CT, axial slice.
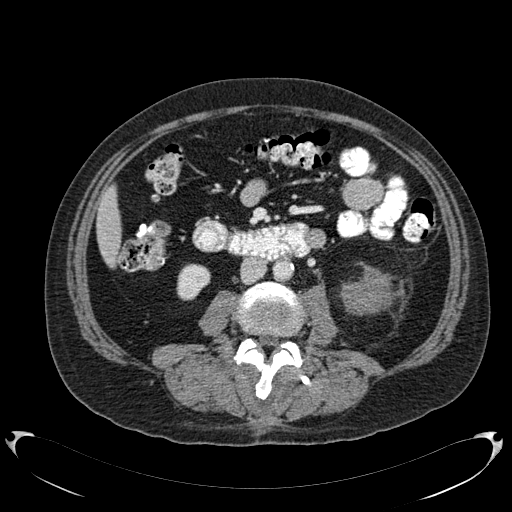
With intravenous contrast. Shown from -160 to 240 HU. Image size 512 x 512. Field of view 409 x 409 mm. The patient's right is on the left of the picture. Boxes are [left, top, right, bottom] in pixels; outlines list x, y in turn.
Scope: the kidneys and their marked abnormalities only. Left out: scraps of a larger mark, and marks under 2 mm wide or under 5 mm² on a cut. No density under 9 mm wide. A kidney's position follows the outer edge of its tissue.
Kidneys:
The right renal parenchyma is at [175, 262, 214, 304], cut through its lower pole. No left kidney tissue is outlined on this cut, only the focal abnormality.
[{"finding": "focal abnormality", "kidney": "left", "size": "40 mm", "density": "attenuation near 40 HU", "location": "outline [365, 266, 370, 266, 382, 272, 392, 287, 391, 301, 389, 304, 381, 310, 374, 313, 363, 313, 349, 310, 346, 308, 343, 298, 343, 289, 346, 285, 352, 283, 359, 283, 362, 281, 366, 274]"}]
No focal abnormality is marked in the right kidney on this image.